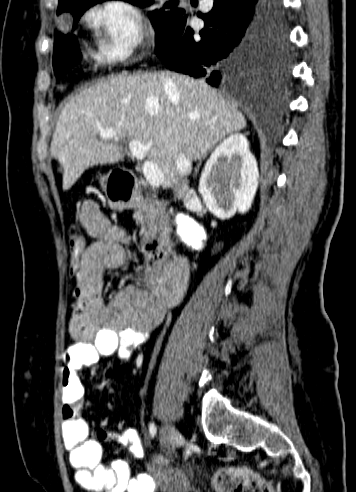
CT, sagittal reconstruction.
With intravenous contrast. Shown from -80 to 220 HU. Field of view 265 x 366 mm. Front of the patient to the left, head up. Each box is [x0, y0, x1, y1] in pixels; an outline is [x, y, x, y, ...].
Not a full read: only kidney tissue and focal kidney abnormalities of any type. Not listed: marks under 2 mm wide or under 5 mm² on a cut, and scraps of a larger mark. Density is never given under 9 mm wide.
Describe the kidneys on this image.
Right kidney tissue: [198, 131, 262, 222].
No focal abnormality is marked in the right kidney on this image.